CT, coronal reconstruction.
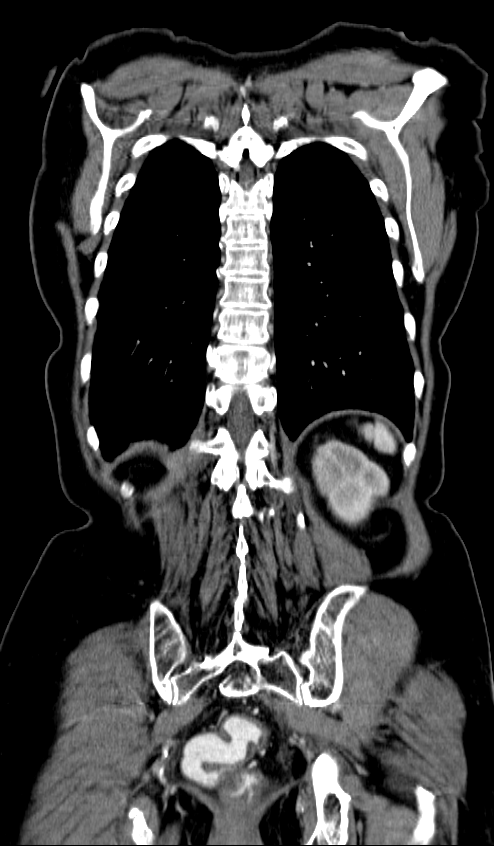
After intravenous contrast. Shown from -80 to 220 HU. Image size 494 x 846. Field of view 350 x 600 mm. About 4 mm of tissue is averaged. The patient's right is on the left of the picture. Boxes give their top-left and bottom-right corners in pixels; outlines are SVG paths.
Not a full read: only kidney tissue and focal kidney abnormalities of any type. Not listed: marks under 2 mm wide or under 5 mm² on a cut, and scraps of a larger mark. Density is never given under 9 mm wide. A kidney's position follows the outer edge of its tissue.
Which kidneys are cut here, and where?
The right kidney is not seen on this cut. The left renal parenchyma is at x1=311 y1=436 x2=391 y2=525.
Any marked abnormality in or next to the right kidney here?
No.
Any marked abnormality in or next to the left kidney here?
No. No focal abnormality is marked in the left kidney on this image.